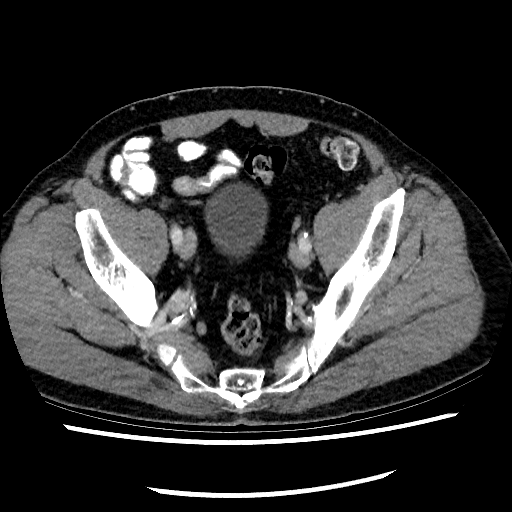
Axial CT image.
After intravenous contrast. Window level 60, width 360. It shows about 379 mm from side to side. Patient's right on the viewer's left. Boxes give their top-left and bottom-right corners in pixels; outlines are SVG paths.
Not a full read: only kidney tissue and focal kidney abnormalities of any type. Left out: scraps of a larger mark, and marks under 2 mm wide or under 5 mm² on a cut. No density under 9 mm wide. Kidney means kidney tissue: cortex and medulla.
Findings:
This slice is roughly 13 cm below the level of the kidneys and shows no kidney.